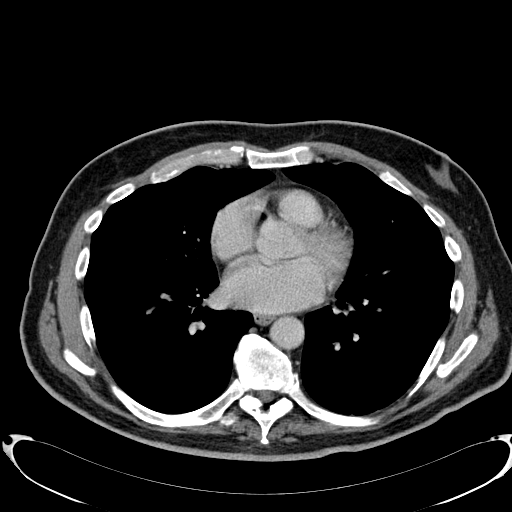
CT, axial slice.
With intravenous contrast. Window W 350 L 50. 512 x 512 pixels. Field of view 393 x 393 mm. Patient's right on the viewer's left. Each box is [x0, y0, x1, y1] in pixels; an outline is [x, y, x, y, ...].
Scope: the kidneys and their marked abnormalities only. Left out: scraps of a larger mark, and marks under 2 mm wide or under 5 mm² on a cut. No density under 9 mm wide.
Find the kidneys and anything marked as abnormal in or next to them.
No kidney is on this slice, which lies about 13 cm above the level of the kidneys.